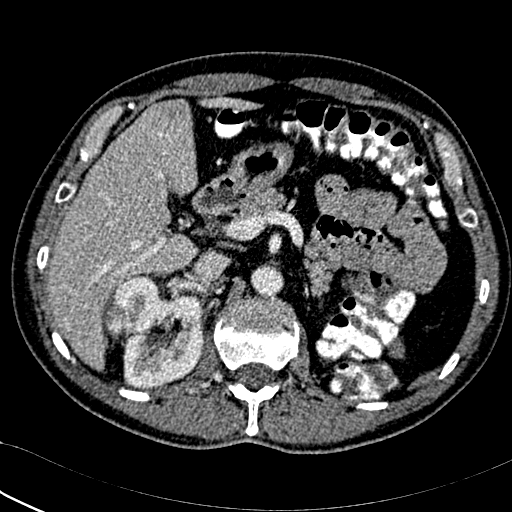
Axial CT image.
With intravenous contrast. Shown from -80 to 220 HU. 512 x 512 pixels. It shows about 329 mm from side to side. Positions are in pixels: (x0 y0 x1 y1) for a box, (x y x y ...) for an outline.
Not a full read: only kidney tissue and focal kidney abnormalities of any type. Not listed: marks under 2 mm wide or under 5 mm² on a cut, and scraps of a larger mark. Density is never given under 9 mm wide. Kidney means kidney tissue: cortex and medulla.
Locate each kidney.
Right kidney (105 276 205 390). The left renal fossa holds no kidney.
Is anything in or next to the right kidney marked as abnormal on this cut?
No. No focal lesion is recorded in the right kidney on this cut.
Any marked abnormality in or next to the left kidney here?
No.